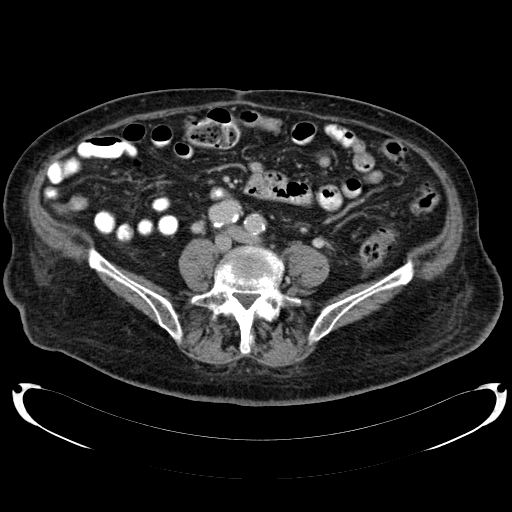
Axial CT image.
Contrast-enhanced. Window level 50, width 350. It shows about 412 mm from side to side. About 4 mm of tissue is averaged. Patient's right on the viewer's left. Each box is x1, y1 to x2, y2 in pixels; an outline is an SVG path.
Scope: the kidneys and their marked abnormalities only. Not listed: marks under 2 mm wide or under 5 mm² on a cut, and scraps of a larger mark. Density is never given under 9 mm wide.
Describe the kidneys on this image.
The slice lies below the level of the kidneys, by roughly 3 cm; no kidney tissue is cut.